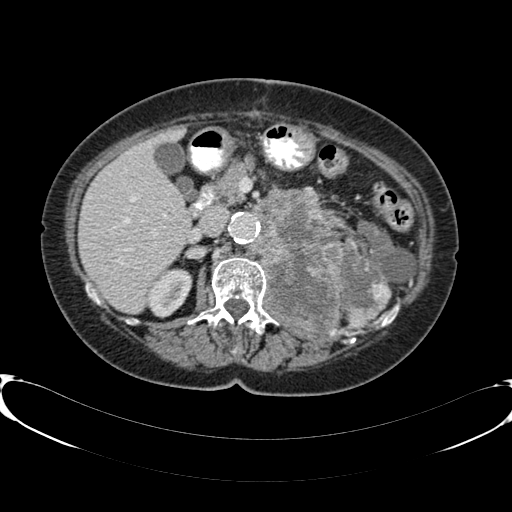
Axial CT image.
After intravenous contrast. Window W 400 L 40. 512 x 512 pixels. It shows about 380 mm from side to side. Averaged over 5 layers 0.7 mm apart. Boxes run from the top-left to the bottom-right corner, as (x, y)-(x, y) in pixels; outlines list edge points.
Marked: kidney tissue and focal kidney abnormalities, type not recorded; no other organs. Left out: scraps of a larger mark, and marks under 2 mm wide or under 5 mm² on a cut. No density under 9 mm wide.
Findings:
Right kidney tissue: outline (174, 269) (182, 269) (191, 276) (191, 287) (189, 294) (183, 301) (182, 305) (174, 313) (169, 315) (168, 317) (158, 317) (157, 315) (152, 313) (148, 296) (150, 295) (150, 292) (156, 282) (159, 279) (161, 279) (162, 276) (165, 275) (167, 272) (173, 271), at the level of its upper third. The left kidney is not seen on this cut.
No focal abnormality is marked in the right kidney on this image.